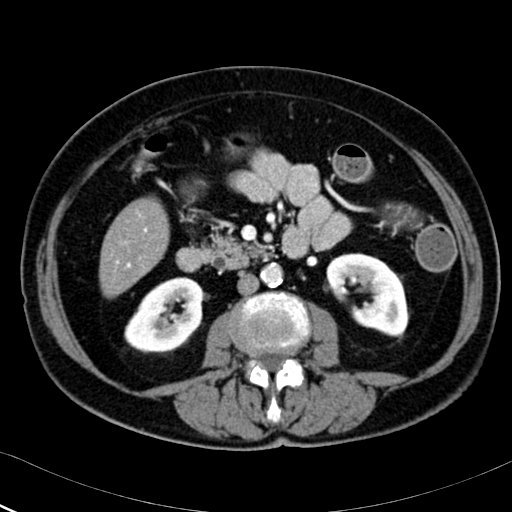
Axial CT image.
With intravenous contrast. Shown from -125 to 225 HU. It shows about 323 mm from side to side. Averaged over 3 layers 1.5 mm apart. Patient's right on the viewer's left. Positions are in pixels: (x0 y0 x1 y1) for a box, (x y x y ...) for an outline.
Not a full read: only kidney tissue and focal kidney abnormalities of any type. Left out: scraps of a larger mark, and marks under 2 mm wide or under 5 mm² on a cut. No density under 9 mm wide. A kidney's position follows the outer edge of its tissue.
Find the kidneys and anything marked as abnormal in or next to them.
Right kidney tissue: (123 276 205 352). The left renal parenchyma is at (325 252 410 337), cut through its interpolar region.
No focal abnormality is marked in either kidney on this image.